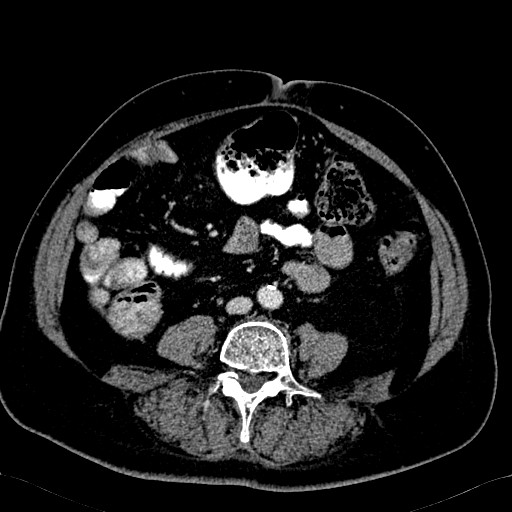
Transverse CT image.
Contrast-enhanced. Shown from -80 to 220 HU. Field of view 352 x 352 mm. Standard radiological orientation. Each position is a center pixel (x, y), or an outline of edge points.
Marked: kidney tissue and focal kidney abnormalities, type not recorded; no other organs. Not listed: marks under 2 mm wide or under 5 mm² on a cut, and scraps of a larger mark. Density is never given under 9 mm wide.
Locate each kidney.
This slice is less than 3 cm below the level of the kidney and shows no kidney.
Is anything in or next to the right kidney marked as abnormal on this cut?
No.
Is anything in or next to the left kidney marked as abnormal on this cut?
No.